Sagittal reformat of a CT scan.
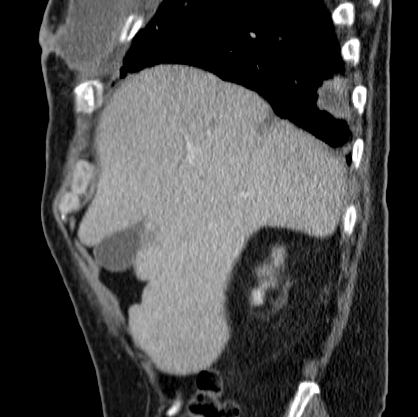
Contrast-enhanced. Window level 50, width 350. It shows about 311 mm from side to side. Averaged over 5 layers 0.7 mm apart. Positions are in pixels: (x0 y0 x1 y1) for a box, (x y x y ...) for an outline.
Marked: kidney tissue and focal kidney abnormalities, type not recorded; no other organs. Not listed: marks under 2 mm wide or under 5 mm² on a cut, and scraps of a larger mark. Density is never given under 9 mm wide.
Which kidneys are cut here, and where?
Right kidney tissue: in two parts, outline (261 282 264 282 266 284 266 289 264 293 264 303 261 305 255 305 252 303 252 300 250 298 250 295) and outline (277 245 281 245 281 250 283 252 283 263 280 269 277 270 272 265 270 259 272 254 276 250).
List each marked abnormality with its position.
No focal abnormality is marked in the right kidney on this image.